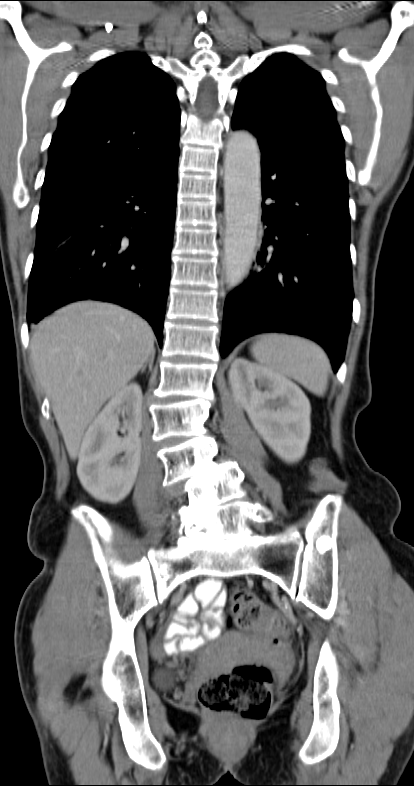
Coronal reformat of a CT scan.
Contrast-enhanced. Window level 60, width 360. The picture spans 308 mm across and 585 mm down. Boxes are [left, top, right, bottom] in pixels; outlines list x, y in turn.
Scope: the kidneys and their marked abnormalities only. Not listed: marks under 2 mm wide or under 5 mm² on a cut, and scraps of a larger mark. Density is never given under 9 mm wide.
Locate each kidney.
The right renal parenchyma is at [75, 380, 145, 505]. Left kidney [226, 355, 313, 465].
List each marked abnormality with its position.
The left kidney shows no marked abnormality here.